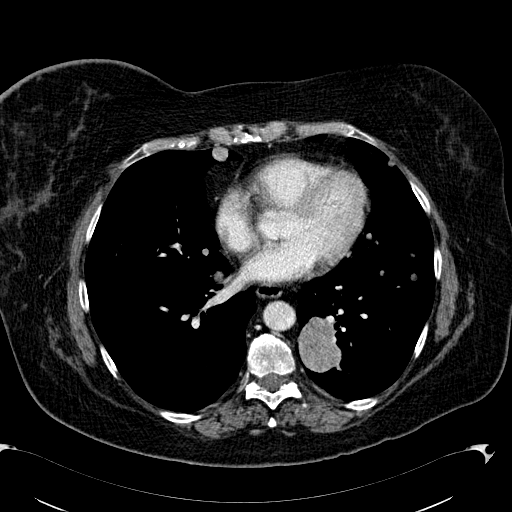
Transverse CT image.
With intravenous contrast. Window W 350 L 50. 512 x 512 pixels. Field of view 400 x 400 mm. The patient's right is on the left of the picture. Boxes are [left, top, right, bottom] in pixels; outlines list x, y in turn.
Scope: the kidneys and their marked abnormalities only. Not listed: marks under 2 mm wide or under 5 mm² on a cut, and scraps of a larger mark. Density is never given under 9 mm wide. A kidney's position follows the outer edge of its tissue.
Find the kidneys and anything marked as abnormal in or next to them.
The slice lies above the level of the kidneys, by roughly 8 cm; no kidney tissue is cut.